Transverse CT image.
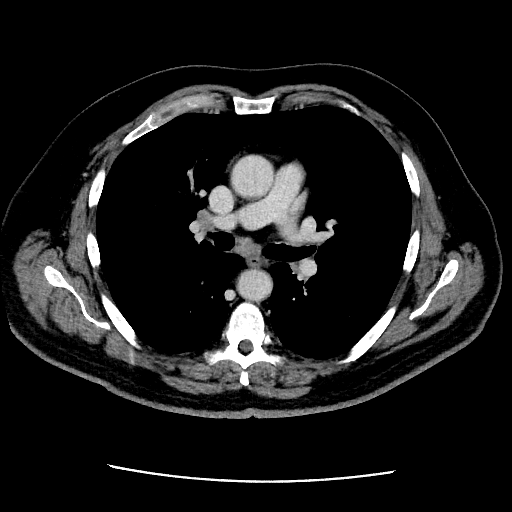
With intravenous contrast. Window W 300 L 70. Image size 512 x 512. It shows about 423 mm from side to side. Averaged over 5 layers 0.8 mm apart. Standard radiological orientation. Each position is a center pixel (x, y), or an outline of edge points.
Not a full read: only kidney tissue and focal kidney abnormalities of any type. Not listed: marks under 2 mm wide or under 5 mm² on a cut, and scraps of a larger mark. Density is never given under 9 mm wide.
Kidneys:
The slice lies above the level of the kidneys, by roughly 15 cm; no kidney tissue is cut.